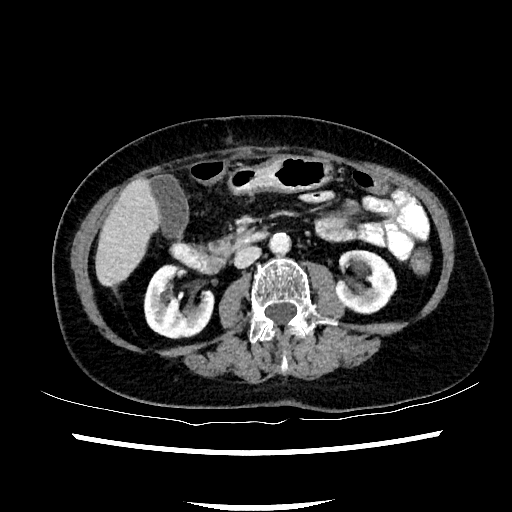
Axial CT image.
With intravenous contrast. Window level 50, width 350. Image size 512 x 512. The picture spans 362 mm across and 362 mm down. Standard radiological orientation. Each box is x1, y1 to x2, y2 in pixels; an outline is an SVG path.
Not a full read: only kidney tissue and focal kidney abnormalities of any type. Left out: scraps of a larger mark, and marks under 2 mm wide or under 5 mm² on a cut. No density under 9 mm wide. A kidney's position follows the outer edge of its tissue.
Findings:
The right renal parenchyma is at x1=143 y1=264 x2=216 y2=339; the slice crosses its middle third. Left kidney tissue: x1=334 y1=248 x2=399 y2=314.
No focal lesion is recorded in either kidney on this cut.